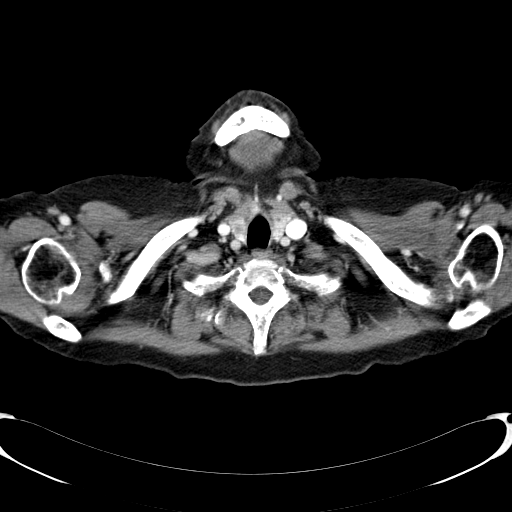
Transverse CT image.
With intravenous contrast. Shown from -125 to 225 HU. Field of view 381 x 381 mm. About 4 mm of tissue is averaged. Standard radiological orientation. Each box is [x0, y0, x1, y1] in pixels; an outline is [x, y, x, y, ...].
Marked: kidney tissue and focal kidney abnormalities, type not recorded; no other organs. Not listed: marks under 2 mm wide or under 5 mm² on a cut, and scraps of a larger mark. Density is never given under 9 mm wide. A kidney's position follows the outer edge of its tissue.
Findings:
The slice lies above the level of the kidney, by roughly 27 cm; no kidney tissue is cut.